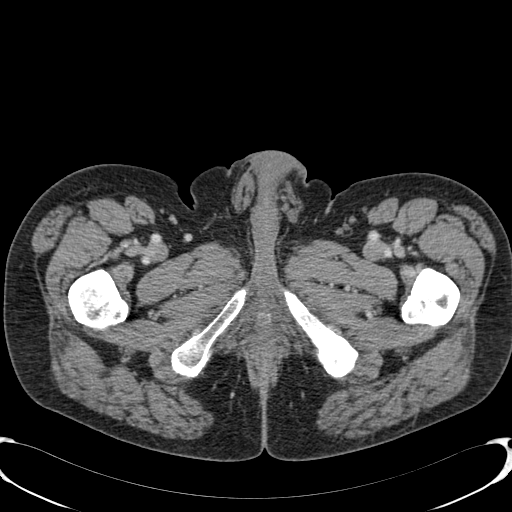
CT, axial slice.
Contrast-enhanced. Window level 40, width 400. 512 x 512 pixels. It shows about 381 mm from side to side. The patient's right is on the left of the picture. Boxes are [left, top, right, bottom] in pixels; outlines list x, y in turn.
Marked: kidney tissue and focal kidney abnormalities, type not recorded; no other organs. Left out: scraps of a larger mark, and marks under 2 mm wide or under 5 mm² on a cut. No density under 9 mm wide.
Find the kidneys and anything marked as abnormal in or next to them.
This slice is roughly 23 cm below the level of the kidneys and shows no kidney.